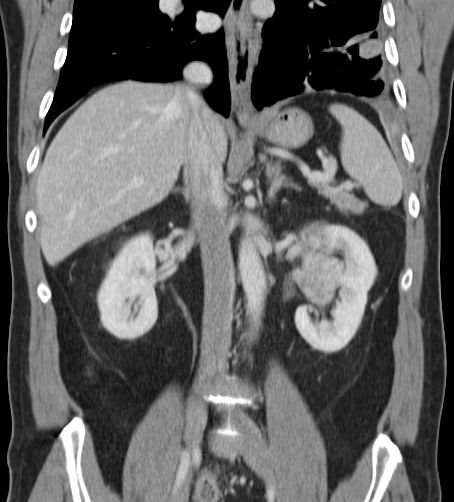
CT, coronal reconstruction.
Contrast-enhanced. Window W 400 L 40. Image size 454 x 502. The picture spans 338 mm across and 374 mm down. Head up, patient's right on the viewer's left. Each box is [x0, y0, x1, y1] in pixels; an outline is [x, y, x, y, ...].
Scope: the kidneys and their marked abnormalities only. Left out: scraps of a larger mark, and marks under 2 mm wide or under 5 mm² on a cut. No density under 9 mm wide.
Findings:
Right kidney [96, 232, 159, 343]. Left kidney tissue: outline [328, 226, 344, 227, 356, 234, 366, 244, 373, 255, 378, 271, 377, 278, 369, 291, 367, 297, 367, 304, 363, 314, 362, 321, 358, 329, 348, 345, 337, 353, 321, 353, 311, 346, 300, 334, 295, 322, 295, 313, 300, 306, 305, 306, 307, 308, 307, 310, 314, 320, 314, 326, 316, 326, 320, 322, 331, 322, 333, 320, 332, 311, 338, 303, 338, 296, 335, 293, 338, 283, 335, 277, 344, 267, 342, 262, 345, 256, 342, 251, 331, 249, 349, 248, 351, 247, 328, 244, 327, 237, 331, 235, 322, 231].
- Focal lesion of the left kidney, medial part, 6.1 x 4.5 cm, outline [315, 223, 327, 225, 324, 228, 323, 231, 331, 234, 327, 238, 327, 242, 329, 244, 335, 244, 339, 246, 351, 246, 333, 248, 331, 250, 333, 252, 337, 253, 334, 256, 339, 259, 344, 268, 335, 278, 338, 282, 337, 290, 335, 292, 332, 302, 328, 304, 310, 304, 309, 299, 301, 292, 301, 290, 296, 284, 293, 271, 301, 258, 299, 256, 292, 255, 296, 250, 302, 248, 301, 247, 295, 244, 301, 239, 300, 236, 304, 227]; attenuation near 95 HU, darker than the nearby kidney tissue (about 135 HU).
No focal lesion is recorded in the right kidney on this cut.